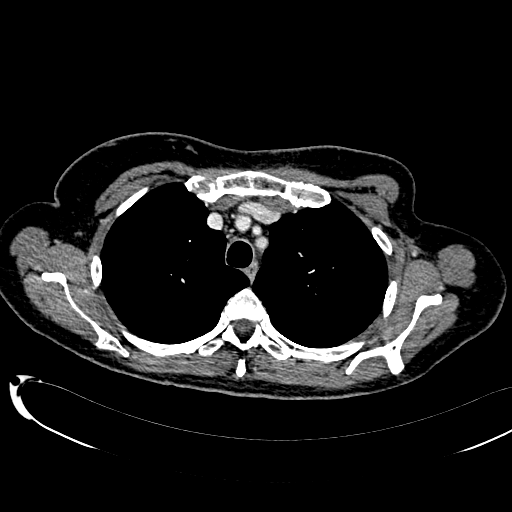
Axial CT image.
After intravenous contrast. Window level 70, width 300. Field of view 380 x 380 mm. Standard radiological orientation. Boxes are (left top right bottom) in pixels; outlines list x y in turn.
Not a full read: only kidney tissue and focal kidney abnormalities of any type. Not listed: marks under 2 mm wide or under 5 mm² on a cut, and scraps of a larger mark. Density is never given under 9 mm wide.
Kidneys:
No kidney is on this slice, which lies roughly 20 cm above the level of the kidneys.